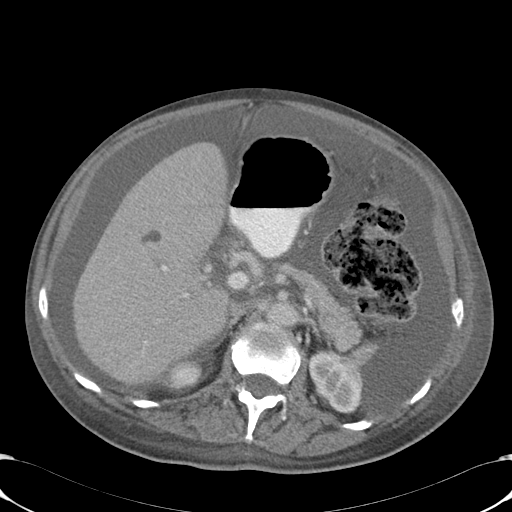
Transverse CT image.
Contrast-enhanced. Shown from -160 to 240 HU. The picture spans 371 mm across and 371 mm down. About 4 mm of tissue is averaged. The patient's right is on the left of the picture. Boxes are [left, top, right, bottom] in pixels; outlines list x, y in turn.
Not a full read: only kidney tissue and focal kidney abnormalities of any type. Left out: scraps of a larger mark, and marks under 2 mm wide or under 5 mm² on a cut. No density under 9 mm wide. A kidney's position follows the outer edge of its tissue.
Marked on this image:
Right kidney tissue: [162, 361, 203, 390]; the slice crosses its upper third. Left kidney [307, 351, 363, 415], at the level of its upper third.
No focal abnormality is marked in either kidney on this image.